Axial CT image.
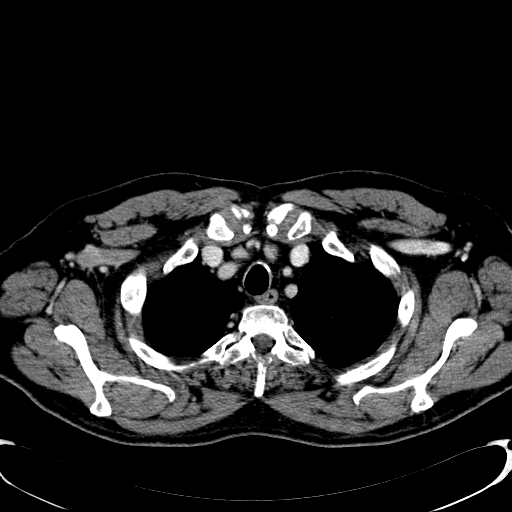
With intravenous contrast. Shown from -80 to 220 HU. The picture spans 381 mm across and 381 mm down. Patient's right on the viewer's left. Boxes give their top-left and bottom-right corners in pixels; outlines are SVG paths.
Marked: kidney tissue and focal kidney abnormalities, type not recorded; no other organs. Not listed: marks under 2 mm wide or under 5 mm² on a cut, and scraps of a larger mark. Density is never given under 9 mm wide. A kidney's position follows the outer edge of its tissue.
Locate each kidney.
No kidney is on this slice, which lies about 26 cm above the level of the kidneys.
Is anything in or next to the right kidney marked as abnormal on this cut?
No.
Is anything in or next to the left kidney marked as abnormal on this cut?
No.